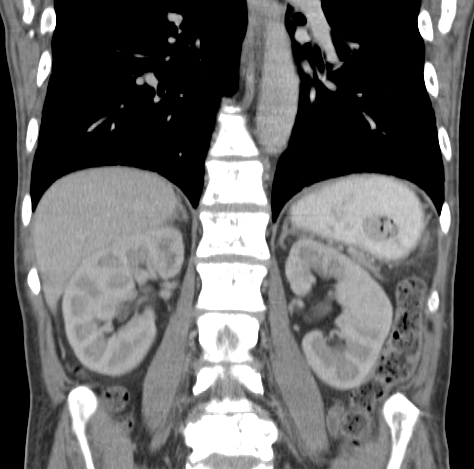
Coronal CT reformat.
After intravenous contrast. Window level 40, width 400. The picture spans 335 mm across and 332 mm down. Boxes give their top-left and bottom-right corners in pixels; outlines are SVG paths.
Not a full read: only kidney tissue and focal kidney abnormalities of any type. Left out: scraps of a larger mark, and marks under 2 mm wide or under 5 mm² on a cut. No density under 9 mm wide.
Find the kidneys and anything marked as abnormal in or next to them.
Right kidney tissue: outline M166 226L176 227L181 234L184 246V256L180 272L174 278H149L145 284H138L134 289L133 299L115 315L112 323V330L104 336L106 339L111 337L112 335L123 329L128 321L136 314H139L146 309H151L153 310L156 317V331L155 337L146 355L137 367L131 372L120 377L103 375L91 369H88L81 363L76 356L66 334L64 317L62 313V302L67 282L72 278L76 268L99 250L127 236L142 234Z. Left kidney tissue: outline M303 238L316 240L355 261L383 289L392 307L393 320L390 331L379 350L377 360L363 382L359 386L354 388L336 389L328 385L316 375L304 354L302 345L303 337L311 331H322L323 338L336 351H341L345 347L346 344L342 338L332 335L331 331H338L341 328L342 323L347 322L337 320L342 308V307L337 301L332 298V295L336 291L334 285L337 282L328 276L320 267H317L314 270V276L316 282L311 288V295L307 297H296L293 293L290 283L286 278L285 263L294 243L299 239Z.